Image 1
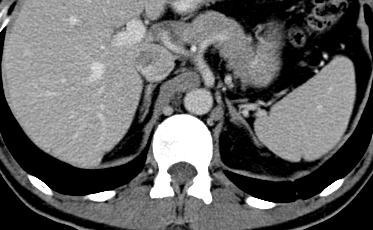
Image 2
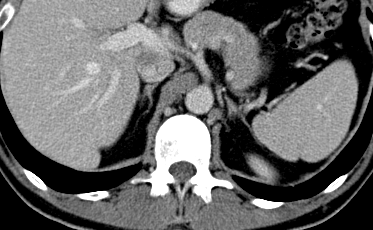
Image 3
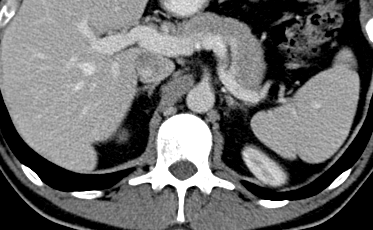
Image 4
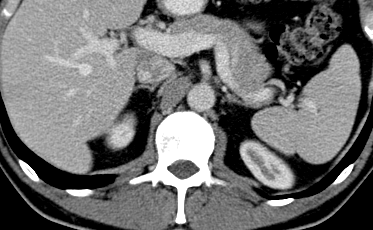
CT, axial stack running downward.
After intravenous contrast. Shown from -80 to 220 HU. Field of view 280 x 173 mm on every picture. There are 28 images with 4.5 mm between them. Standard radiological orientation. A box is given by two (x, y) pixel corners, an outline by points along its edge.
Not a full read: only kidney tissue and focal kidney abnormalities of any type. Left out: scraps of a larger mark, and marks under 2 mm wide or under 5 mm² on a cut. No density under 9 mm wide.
The left kidney comes into view on image 2. Right kidney: first seen on image 4. Image 3: left kidney (239, 144)-(289, 189). No focal lesion is marked on images 1 to 4.
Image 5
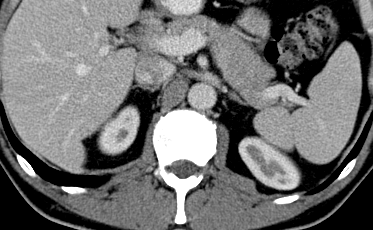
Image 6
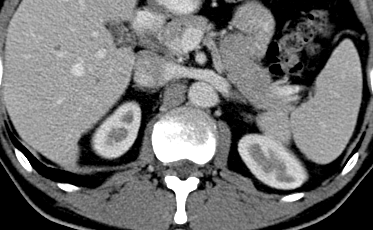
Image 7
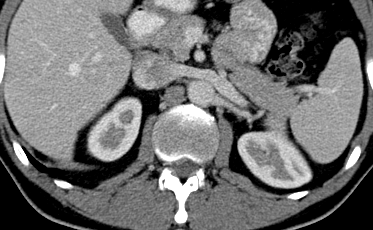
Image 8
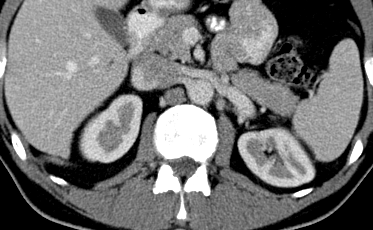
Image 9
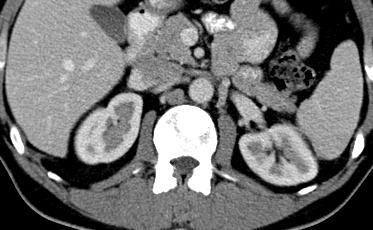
On image 8, right kidney (78, 92)-(145, 165) and left kidney (236, 126)-(317, 189). No focal lesion is marked on images 5 to 9.
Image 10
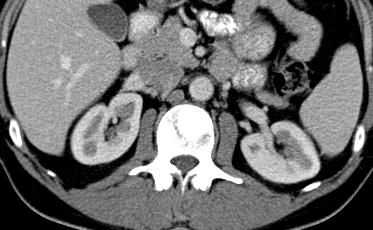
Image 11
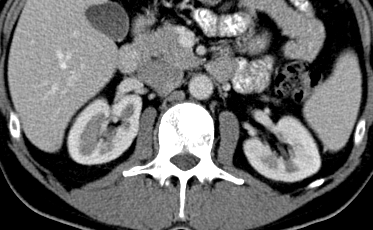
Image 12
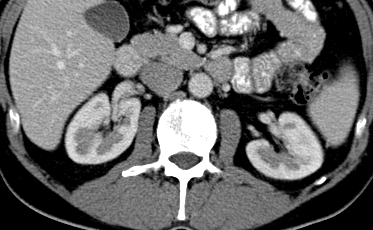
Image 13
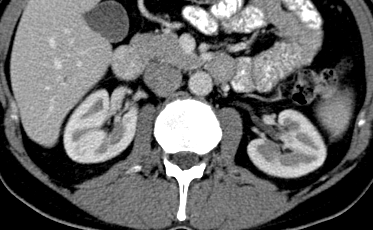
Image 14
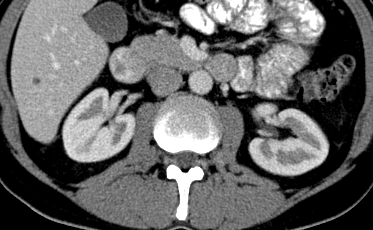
On image 11, right kidney (66, 93)-(145, 167) and left kidney (242, 115)-(323, 183). Images 10 to 14: no focal lesion recorded.
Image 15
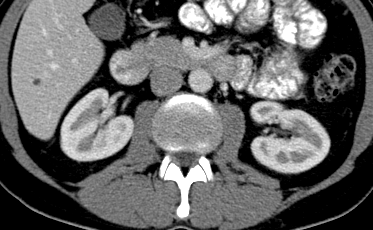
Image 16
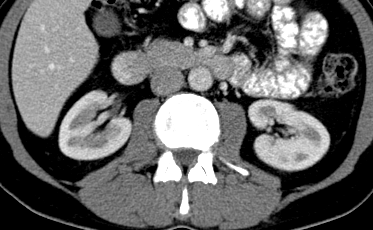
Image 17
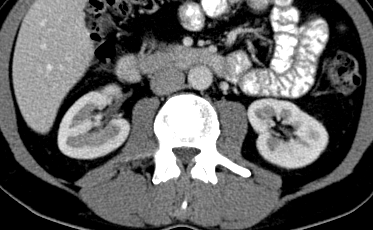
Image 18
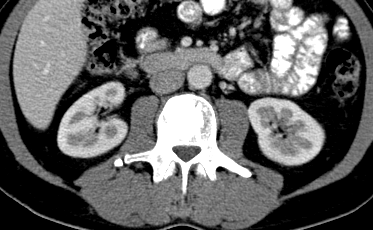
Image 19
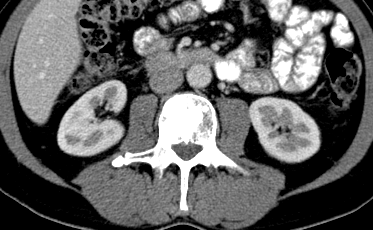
On image 16, right kidney (57, 89)-(133, 162) and left kidney (246, 97)-(332, 172). No focal lesion is marked on images 15 to 19.
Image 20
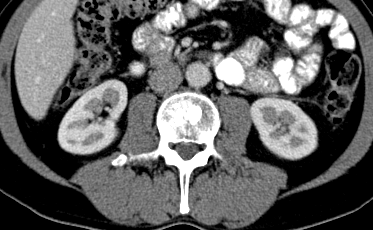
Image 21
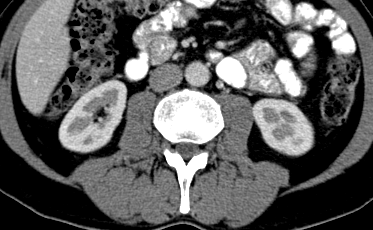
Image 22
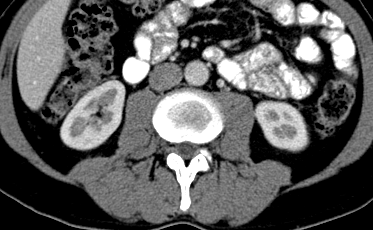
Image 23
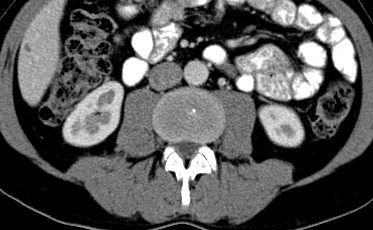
Image 21: right kidney (57, 78)-(129, 154) and left kidney (251, 96)-(315, 159). Images 20 to 23: no focal lesion recorded.
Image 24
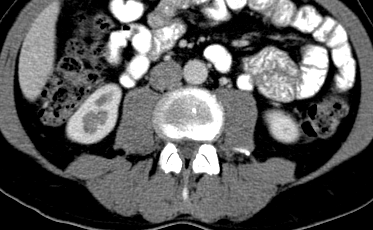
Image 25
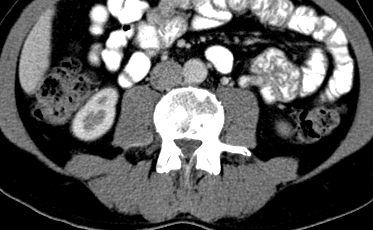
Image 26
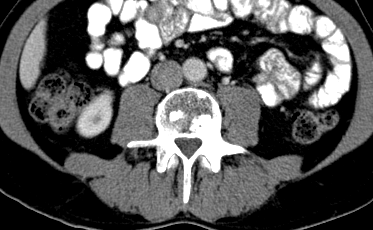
On image 25, right kidney (70, 85)-(120, 144) and left kidney (275, 120)-(295, 139). No focal lesion is marked on images 24 to 26. The left kidney ends on image 25.
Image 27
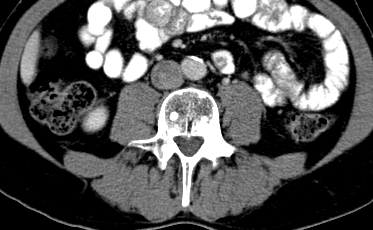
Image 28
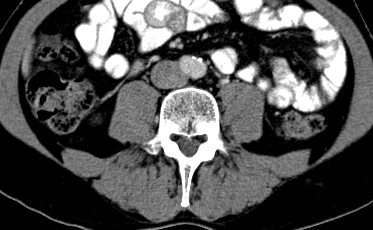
Images 27 to 28: no focal lesion recorded. Right kidney: last seen on image 27.
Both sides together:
The right kidney measures about 11.5 cm from pole to pole (tissue volume about 160 mL), with no marked focal lesions.
The left kidney measures about 11.5 cm from pole to pole (tissue volume about 150 mL), with no marked focal lesions.